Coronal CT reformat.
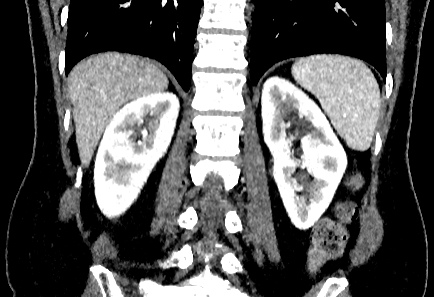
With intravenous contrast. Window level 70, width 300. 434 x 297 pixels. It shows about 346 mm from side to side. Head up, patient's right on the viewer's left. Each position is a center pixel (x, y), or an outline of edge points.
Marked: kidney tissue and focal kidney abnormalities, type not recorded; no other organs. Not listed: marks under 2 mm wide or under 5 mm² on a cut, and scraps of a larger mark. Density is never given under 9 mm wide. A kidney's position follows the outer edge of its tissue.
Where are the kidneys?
Right kidney tissue: outline (161, 92) (172, 93) (176, 95) (180, 100) (177, 125) (173, 136) (170, 140) (169, 145) (162, 155) (162, 158) (156, 164) (137, 197) (121, 215) (115, 218) (108, 218) (100, 211) (94, 190) (94, 169) (97, 156) (97, 149) (100, 145) (109, 123) (122, 107) (137, 98) (158, 94). Left kidney tissue: outline (272, 76) (281, 76) (289, 80) (299, 89) (303, 90) (316, 102) (325, 115) (327, 121) (334, 130) (346, 153) (347, 166) (343, 178) (338, 185) (330, 204) (317, 222) (307, 230) (301, 230) (297, 228) (290, 219) (290, 216) (281, 198) (281, 194) (278, 189) (278, 184) (275, 180) (272, 156) (263, 138) (263, 122) (261, 112) (261, 99) (263, 96) (262, 89).
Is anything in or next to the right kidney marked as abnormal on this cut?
No. No focal abnormality is recorded in the right kidney on this cut.
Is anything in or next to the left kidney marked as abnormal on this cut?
No. No focal abnormality is marked in the left kidney on this image.